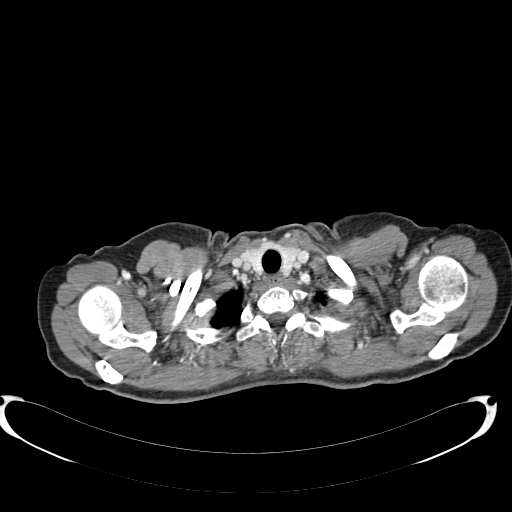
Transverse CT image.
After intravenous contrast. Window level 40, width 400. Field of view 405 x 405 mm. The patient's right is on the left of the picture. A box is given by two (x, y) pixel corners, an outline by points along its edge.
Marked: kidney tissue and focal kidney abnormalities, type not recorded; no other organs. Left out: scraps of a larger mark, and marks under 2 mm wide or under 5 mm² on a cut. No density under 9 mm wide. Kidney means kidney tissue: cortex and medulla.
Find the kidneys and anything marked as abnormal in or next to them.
The slice lies above the level of the kidney, by roughly 26 cm; no kidney tissue is cut.